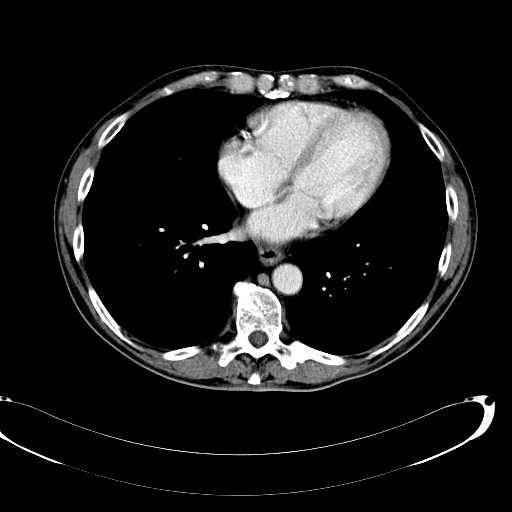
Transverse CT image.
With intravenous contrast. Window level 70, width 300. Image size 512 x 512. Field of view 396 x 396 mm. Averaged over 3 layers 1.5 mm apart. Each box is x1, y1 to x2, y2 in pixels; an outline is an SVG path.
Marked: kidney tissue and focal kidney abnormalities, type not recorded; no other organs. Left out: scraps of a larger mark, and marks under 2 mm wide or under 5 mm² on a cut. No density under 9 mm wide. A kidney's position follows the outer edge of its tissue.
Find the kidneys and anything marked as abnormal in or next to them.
No kidney is on this slice, which lies about 8 cm above the level of the kidney.